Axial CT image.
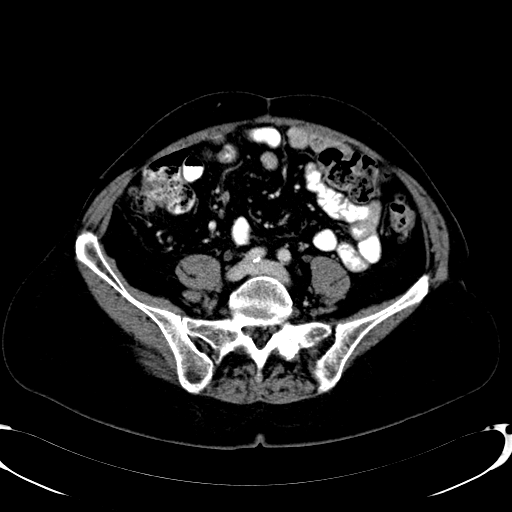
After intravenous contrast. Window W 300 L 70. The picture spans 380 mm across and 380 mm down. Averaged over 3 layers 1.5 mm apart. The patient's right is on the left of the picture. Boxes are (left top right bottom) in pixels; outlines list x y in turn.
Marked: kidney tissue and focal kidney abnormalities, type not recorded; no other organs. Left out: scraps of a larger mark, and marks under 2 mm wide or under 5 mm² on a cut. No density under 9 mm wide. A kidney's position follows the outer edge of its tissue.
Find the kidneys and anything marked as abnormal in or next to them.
The slice lies below the level of the kidneys, by roughly 4 cm; no kidney tissue is cut.